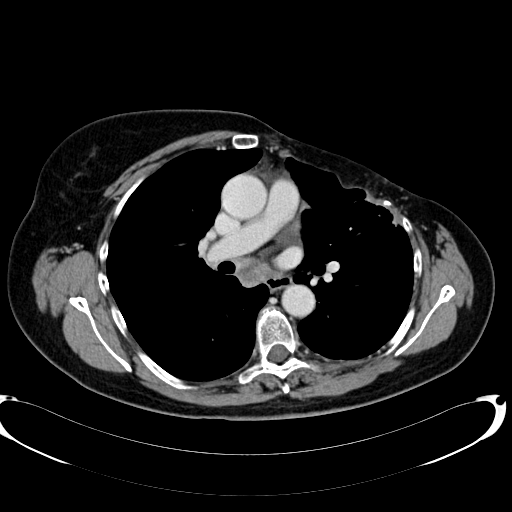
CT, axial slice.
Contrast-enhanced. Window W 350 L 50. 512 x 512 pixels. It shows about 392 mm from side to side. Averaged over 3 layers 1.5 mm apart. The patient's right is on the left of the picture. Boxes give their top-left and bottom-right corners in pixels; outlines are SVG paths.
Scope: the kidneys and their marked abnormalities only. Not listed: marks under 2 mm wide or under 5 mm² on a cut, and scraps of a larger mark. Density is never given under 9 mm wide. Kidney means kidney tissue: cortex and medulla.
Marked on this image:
The slice lies above the level of the kidneys, by roughly 15 cm; no kidney tissue is cut.